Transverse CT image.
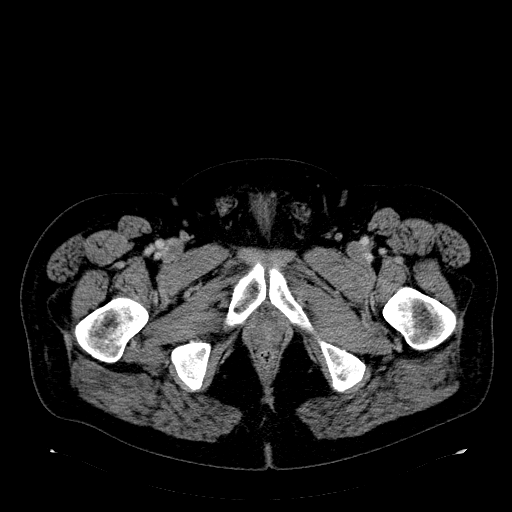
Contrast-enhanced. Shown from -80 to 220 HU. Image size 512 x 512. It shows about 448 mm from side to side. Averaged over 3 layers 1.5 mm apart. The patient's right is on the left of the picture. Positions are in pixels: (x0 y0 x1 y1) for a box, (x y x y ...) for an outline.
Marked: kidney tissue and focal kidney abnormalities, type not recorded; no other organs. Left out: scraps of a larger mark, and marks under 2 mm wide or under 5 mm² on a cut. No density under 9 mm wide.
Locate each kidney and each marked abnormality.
This slice is about 26 cm below the level of the kidneys and shows no kidney.